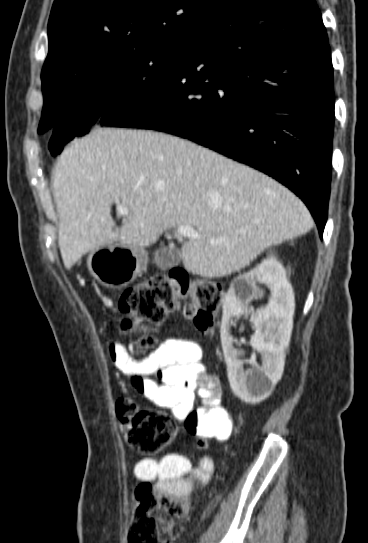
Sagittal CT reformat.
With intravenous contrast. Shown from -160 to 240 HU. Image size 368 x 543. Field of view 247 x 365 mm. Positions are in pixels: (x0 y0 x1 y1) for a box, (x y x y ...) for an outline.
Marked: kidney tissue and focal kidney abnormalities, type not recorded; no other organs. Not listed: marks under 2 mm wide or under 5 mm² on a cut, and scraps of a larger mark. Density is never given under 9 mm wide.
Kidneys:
Right kidney tissue: outline (266 257 277 257 284 271 287 274 291 275 291 284 294 288 295 293 295 312 293 316 291 341 289 348 285 350 285 351 288 353 284 358 283 375 276 388 271 392 270 381 257 368 256 369 248 377 250 390 249 391 252 395 256 396 261 395 263 391 270 392 264 400 258 404 251 404 243 400 231 388 228 375 228 368 226 366 225 358 222 351 220 328 223 316 223 299 227 290 230 286 233 286 235 293 239 299 246 299 248 295 252 293 252 287 248 281 238 278 252 266 258 263 262 263).
The right kidney has a lesion of 16 mm, anterior part, at (229 278 253 300); attenuation near 10 HU, near water density, darker than the nearby kidney tissue (about 100 HU). Lesion of the right kidney, lower pole, 19 mm, at (247 367 273 397); average density 20 HU, darker than the nearby kidney tissue (about 105 HU). Right renal lesion, at (266 249 278 258); only its edge is cut here.